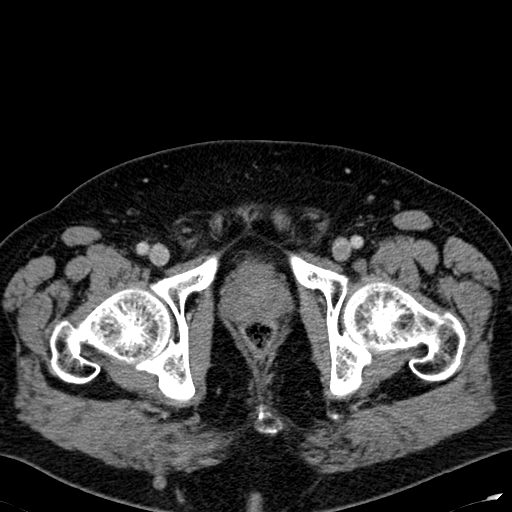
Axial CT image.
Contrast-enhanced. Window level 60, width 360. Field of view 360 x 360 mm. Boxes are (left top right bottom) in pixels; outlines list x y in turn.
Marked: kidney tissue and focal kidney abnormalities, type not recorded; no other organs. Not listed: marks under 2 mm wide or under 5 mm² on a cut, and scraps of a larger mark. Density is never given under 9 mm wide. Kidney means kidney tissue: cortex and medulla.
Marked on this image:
This slice is about 20 cm below the level of the kidneys and shows no kidney.